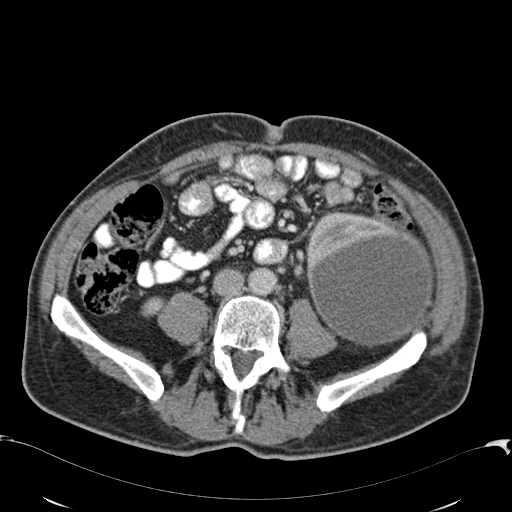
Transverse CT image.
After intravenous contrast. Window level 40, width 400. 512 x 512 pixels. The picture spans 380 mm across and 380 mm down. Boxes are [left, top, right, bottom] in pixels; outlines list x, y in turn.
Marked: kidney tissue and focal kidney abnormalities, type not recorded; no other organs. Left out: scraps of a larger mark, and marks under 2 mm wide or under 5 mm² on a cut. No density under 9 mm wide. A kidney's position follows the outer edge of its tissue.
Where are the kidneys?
Right kidney tissue: outline [154, 298, 158, 298, 162, 300, 162, 306, 160, 307, 160, 309, 156, 313, 152, 314, 147, 313, 146, 311, 147, 302, 148, 300], at the level of its lower pole. Left kidney tissue: outline [331, 213, 349, 214, 372, 222, 376, 222, 389, 228, 389, 230, 391, 232, 370, 233, 356, 240, 350, 241, 322, 257, 313, 266, 310, 270, 309, 249, 311, 234, 320, 221, 325, 216].
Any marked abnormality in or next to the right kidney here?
No. No lesion is recorded in the right kidney on this cut.
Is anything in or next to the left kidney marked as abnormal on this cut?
Yes. Lesion of the left kidney, 93 x 87 mm, outline [369, 233, 398, 233, 412, 237, 418, 241, 427, 252, 432, 265, 433, 273, 433, 291, 431, 305, 422, 323, 412, 333, 401, 340, 382, 345, 359, 344, 338, 336, 329, 327, 320, 313, 313, 300, 309, 288, 309, 272, 313, 265, 321, 257, 349, 241, 355, 240]; average density 20 HU, close to water in density, darker than the nearby kidney tissue (about 90 HU).